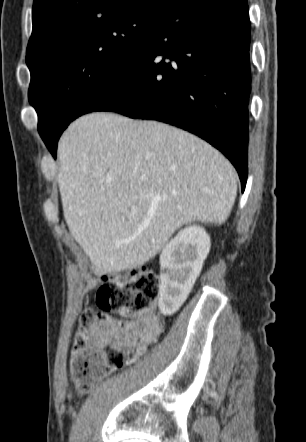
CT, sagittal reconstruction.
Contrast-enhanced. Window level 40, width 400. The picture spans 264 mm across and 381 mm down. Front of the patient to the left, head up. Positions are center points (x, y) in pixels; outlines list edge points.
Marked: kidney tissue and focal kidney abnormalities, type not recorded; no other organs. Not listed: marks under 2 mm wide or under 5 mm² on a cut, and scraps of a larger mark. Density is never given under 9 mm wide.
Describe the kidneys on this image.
Right kidney tissue: outline (188, 226) (198, 226) (205, 233) (210, 242) (209, 253) (204, 261) (195, 284) (179, 310) (176, 310) (173, 313) (163, 313) (156, 298) (159, 295) (159, 275) (161, 272) (164, 274) (169, 270) (167, 268) (161, 270) (161, 253) (166, 244).
| Finding and side | Description | Size on this cut | Attenuation | Position |
|---|---|---|---|---|
| focal abnormality, right kidney | anterior part | 8 by 5 mm | - | center (164, 271) |